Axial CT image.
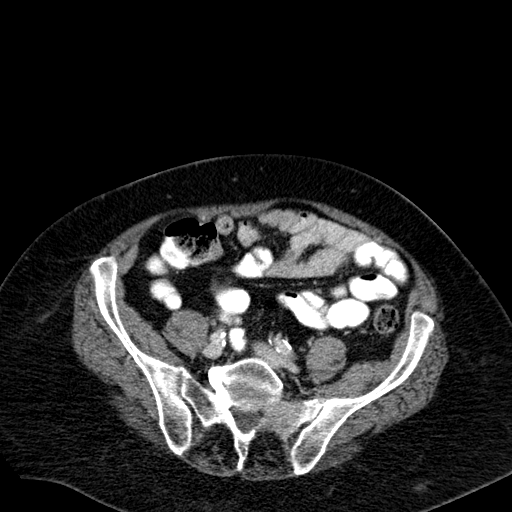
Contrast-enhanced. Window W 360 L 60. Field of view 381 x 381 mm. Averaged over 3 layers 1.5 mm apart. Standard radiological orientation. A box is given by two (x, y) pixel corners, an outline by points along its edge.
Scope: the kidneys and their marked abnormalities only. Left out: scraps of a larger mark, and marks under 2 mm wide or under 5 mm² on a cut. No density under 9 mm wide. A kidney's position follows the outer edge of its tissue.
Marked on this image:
The slice lies below the level of the kidneys, by about 6 cm; no kidney tissue is cut.